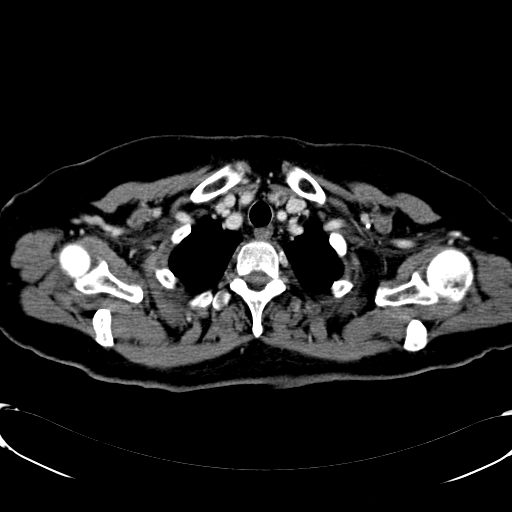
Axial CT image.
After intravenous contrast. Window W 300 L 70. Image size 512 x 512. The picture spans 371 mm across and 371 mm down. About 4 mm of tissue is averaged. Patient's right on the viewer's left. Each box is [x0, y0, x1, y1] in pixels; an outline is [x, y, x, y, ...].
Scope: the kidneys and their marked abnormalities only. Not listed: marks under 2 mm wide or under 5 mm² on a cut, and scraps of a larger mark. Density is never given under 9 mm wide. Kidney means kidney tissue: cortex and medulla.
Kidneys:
This slice is about 22 cm above the level of the kidneys and shows no kidney.